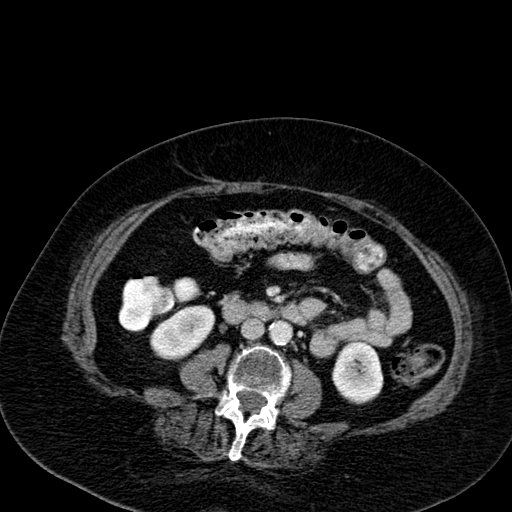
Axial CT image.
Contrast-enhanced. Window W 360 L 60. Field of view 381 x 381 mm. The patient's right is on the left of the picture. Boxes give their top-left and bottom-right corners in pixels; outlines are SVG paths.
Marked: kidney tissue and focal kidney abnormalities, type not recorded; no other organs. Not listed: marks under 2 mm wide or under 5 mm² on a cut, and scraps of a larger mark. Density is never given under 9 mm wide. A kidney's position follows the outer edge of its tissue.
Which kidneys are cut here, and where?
Right kidney tissue: outline M192 306H204L211 310L212 315L214 316V325L212 326L211 331L208 333V335L204 338L202 343L198 347L193 349L185 356L176 357L175 359H172L171 357H163L159 355L153 348V332L161 323L166 321L173 314L185 308H190Z, at the level of its lower third. Left kidney tissue: outline M351 343H364L370 345L375 349L376 354L379 357L380 369L382 370L383 375L382 388L380 389L378 395L368 400L367 402H353L352 400L345 398L341 394L339 389L336 387L335 383L333 382V370L335 369L337 357L339 356L340 352L343 350L344 347Z, cut through its lower third.
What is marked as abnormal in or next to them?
No focal lesion is recorded in either kidney on this cut.